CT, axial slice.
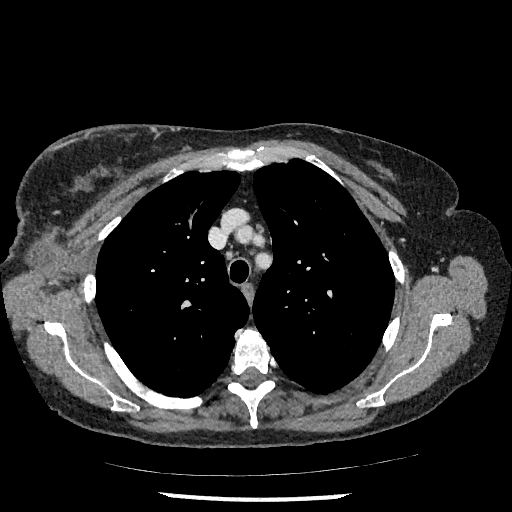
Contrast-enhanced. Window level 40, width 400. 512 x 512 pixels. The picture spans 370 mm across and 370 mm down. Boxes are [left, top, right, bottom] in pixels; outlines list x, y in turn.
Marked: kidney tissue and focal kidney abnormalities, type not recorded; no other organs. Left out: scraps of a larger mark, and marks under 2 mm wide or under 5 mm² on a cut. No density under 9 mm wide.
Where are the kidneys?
No kidney is on this slice, which lies about 21 cm above the level of the kidneys.
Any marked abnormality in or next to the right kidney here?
No.
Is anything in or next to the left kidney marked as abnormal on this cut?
No.